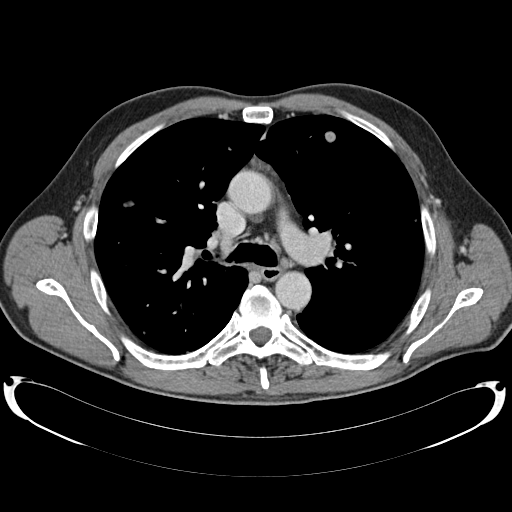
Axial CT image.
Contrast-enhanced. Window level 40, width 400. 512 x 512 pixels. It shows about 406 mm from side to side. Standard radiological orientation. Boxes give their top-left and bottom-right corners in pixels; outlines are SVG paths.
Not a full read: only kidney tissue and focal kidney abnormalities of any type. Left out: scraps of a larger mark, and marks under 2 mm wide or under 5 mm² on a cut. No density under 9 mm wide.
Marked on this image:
No kidney is on this slice, which lies about 18 cm above the level of the kidneys.